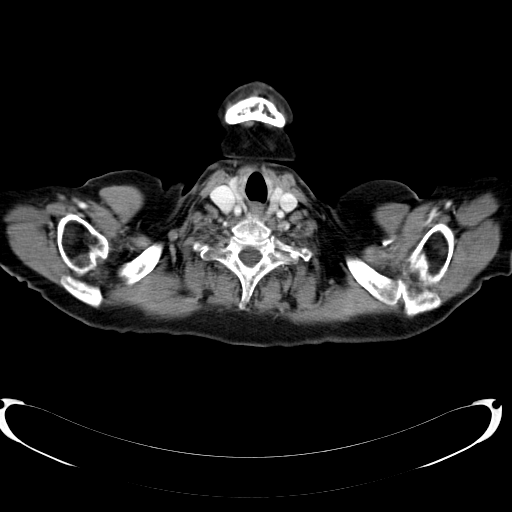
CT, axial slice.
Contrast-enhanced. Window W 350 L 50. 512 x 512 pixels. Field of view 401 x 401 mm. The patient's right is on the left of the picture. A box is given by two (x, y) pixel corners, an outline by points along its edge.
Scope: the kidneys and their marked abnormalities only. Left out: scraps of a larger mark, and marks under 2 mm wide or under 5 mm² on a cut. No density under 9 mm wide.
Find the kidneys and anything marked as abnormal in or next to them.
This slice is about 24 cm above the level of the kidneys and shows no kidney.